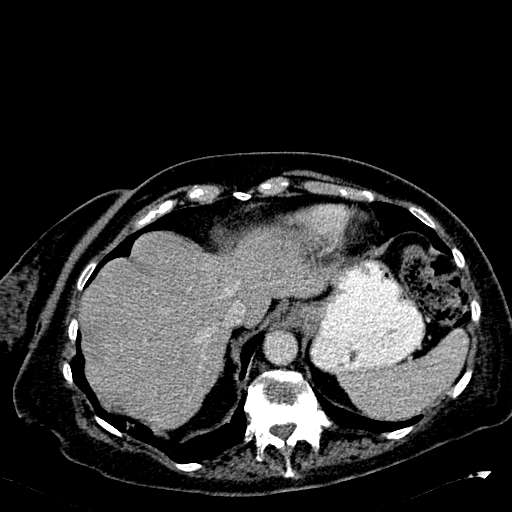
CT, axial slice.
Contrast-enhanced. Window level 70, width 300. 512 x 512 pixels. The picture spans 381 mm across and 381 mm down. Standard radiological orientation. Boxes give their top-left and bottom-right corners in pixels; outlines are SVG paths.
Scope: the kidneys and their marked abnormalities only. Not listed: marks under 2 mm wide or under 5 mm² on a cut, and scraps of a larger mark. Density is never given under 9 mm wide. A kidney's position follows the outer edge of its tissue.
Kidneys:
This slice is less than 3 cm above the level of the kidneys and shows no kidney.